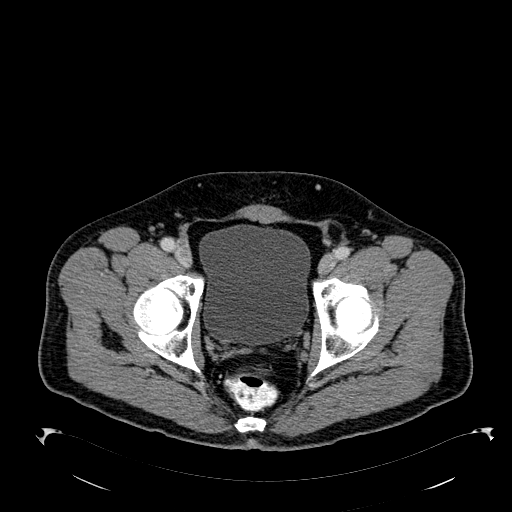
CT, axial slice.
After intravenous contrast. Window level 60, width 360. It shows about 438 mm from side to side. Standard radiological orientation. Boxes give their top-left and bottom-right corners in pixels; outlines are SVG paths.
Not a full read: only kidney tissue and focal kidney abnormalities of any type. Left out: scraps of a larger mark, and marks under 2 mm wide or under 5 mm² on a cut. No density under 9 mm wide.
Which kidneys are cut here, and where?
No kidney is on this slice, which lies about 15 cm below the level of the kidneys.
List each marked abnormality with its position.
None.